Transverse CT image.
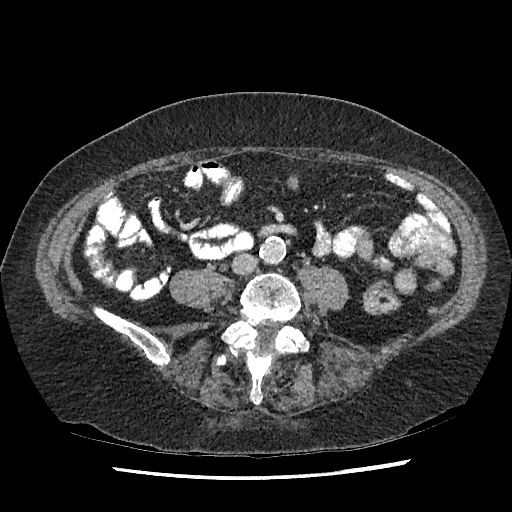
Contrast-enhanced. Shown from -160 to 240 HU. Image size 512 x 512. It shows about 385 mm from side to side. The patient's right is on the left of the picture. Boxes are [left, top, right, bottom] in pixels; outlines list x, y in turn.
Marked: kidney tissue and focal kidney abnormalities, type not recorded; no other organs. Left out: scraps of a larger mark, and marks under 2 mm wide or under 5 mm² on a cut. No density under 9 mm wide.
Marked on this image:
This slice is roughly 3 cm below the level of the kidneys and shows no kidney.